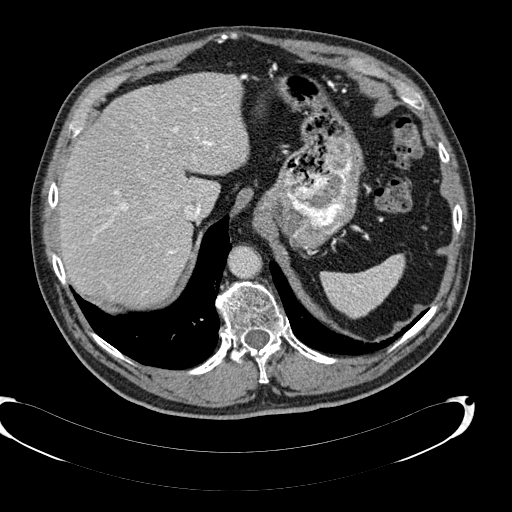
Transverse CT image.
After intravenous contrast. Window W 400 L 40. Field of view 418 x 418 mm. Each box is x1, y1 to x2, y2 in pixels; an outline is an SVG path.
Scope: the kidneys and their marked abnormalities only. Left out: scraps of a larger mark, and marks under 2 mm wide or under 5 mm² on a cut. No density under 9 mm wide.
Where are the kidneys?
The slice lies above the level of the kidneys, by about 4 cm; no kidney tissue is cut.
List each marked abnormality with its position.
None.